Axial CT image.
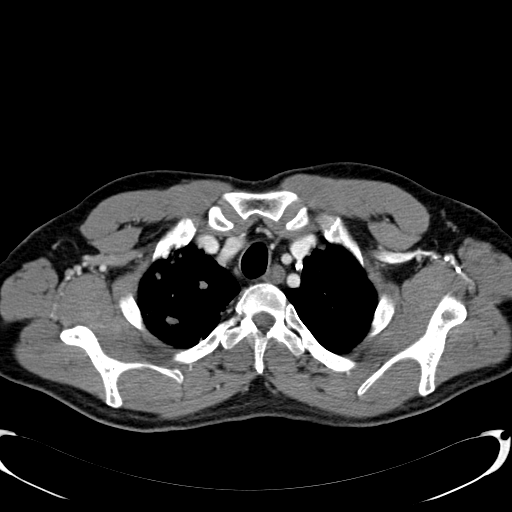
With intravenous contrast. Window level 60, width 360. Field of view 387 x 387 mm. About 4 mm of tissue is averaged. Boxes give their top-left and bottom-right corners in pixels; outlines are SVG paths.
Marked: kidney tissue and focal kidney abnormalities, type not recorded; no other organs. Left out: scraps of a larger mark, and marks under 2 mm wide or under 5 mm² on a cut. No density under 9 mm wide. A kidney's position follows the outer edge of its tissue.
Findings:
This slice is about 22 cm above the level of the kidney and shows no kidney.